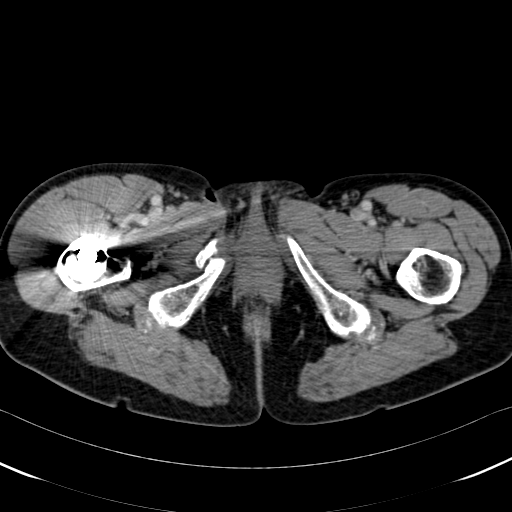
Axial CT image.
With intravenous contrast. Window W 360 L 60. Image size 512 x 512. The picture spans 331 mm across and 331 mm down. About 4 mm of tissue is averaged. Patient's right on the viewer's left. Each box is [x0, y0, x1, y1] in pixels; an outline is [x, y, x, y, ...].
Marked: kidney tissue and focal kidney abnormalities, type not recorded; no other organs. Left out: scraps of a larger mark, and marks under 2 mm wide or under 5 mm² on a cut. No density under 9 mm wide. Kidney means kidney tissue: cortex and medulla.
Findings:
The slice lies below the level of the kidneys, by about 16 cm; no kidney tissue is cut.